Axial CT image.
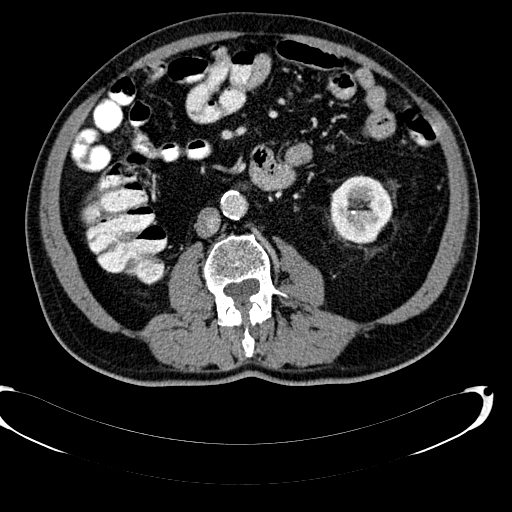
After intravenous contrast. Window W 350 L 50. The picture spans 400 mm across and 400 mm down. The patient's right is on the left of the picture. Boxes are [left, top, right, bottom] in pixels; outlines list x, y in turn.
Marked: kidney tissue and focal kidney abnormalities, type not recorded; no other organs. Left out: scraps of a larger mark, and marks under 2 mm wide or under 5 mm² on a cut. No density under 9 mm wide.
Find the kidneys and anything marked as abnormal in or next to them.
There is no right kidney. The left renal parenchyma is at [330, 173, 394, 245], cut through its lower pole.
No lesion is recorded in the left kidney on this cut.